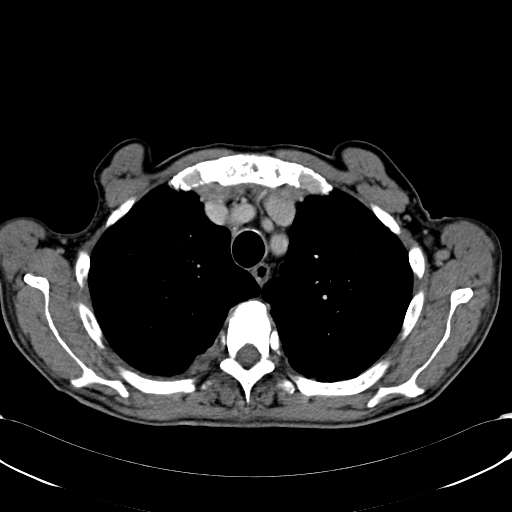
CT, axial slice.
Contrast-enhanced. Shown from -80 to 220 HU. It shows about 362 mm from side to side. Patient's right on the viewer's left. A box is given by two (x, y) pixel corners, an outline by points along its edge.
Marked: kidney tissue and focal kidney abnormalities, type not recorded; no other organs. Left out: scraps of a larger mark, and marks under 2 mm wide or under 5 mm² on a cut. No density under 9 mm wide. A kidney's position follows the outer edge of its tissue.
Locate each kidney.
No kidney is on this slice, which lies roughly 23 cm above the level of the kidneys.
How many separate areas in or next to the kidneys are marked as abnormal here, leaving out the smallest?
None.